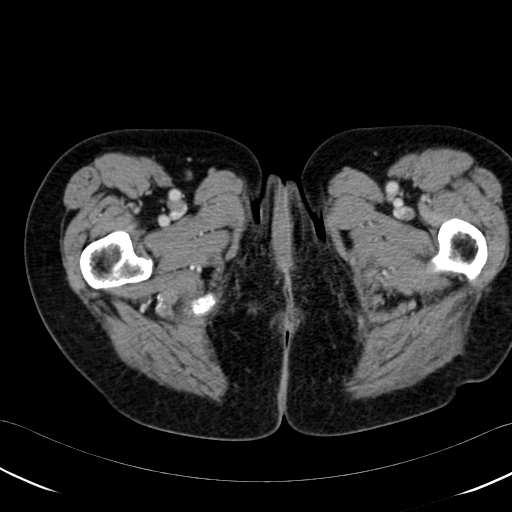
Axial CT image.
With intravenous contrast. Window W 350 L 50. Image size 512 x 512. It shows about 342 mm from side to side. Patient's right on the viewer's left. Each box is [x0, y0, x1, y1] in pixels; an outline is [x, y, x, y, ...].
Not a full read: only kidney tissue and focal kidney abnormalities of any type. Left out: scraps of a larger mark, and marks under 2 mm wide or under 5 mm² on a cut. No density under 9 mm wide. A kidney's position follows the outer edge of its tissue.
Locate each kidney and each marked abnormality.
The slice lies below the level of the kidneys, by about 20 cm; no kidney tissue is cut.